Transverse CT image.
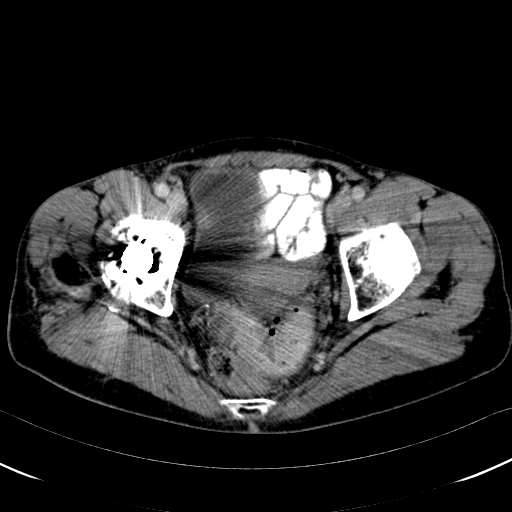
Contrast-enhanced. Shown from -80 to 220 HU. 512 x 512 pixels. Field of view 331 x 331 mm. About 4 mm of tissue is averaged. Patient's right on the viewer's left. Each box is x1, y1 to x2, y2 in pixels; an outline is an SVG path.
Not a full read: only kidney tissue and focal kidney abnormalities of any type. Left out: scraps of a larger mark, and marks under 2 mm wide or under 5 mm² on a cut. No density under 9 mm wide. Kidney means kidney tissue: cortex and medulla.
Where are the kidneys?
No kidney is on this slice, which lies about 9 cm below the level of the kidneys.
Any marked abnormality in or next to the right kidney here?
No.
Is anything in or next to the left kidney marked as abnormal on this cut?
No.